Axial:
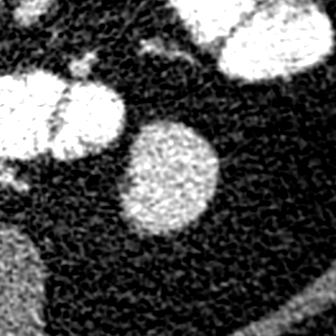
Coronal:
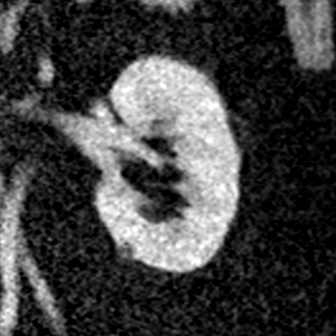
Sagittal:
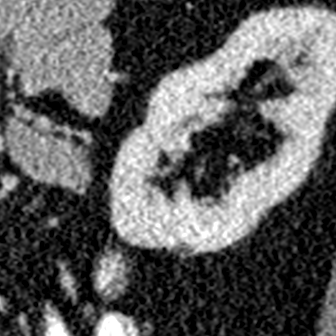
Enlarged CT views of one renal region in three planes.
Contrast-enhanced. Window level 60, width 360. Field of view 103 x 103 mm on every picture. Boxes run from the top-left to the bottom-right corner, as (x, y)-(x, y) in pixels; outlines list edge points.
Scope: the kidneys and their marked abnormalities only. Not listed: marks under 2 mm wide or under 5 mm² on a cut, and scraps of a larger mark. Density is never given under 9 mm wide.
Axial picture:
Left kidney tissue: outline (154, 122) (180, 122) (182, 127) (187, 127) (192, 132) (200, 135) (211, 146) (212, 152) (216, 156) (216, 191) (214, 198) (207, 205) (206, 211) (190, 227) (185, 227) (182, 232) (175, 232) (173, 234) (143, 234) (136, 232) (122, 216) (120, 194) (129, 193) (137, 185) (137, 182) (134, 181) (135, 175) (130, 172) (130, 153) (132, 147) (138, 133) (145, 127) (151, 127), at the level of its lower pole.
7 mm focal lesion of the left kidney, medial part, at (115, 171)-(139, 196).
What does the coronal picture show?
Left kidney tissue: outline (150, 57) (163, 57) (168, 60) (186, 63) (215, 88) (226, 110) (227, 123) (234, 138) (239, 158) (237, 211) (224, 241) (218, 247) (214, 257) (203, 267) (181, 275) (171, 275) (165, 271) (147, 267) (137, 259) (136, 249) (131, 244) (126, 241) (116, 242) (103, 222) (98, 206) (99, 187) (107, 180) (112, 180) (118, 185) (130, 197) (137, 210) (151, 222) (178, 220) (187, 203) (187, 197) (183, 191) (184, 176) (165, 128) (161, 127) (147, 134) (132, 132) (114, 106) (112, 100) (112, 88) (120, 79) (123, 72) (135, 63).
The left kidney has a focal lesion of 7 mm, medial lower pole, at (115, 238)-(139, 262).
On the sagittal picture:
Left kidney tissue: outline (309, 6) (326, 9) (335, 15) (335, 105) (330, 112) (326, 130) (322, 134) (314, 166) (304, 181) (289, 197) (264, 214) (258, 223) (237, 243) (217, 252) (197, 254) (182, 241) (178, 242) (174, 247) (147, 247) (134, 242) (131, 237) (120, 236) (110, 212) (112, 174) (122, 147) (127, 142) (130, 134) (145, 120) (158, 85) (167, 77) (179, 71) (209, 60) (235, 34) (245, 21) (266, 14) (271, 10).
- Focal lesion of the left kidney, lower pole, 6 mm, at (171, 239)-(195, 261).
Axial (115, 171)-(139, 196), coronal (115, 238)-(139, 262) and sagittal (171, 239)-(195, 261) show the same focal lesion: left kidney, medial lower pole, transverse 6 mm, AP 6 mm, craniocaudal 6 mm.